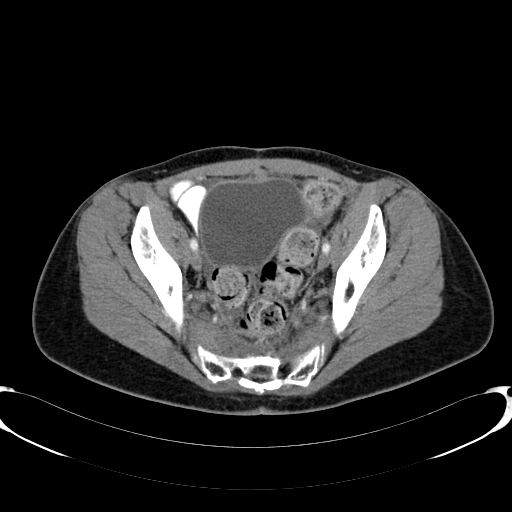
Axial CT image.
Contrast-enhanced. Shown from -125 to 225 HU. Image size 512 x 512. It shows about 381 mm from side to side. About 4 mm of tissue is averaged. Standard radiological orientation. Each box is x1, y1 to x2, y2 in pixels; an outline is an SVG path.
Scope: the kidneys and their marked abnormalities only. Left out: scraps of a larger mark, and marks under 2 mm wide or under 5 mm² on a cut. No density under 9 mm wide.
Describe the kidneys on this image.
The slice lies below the level of the kidneys, by about 10 cm; no kidney tissue is cut.